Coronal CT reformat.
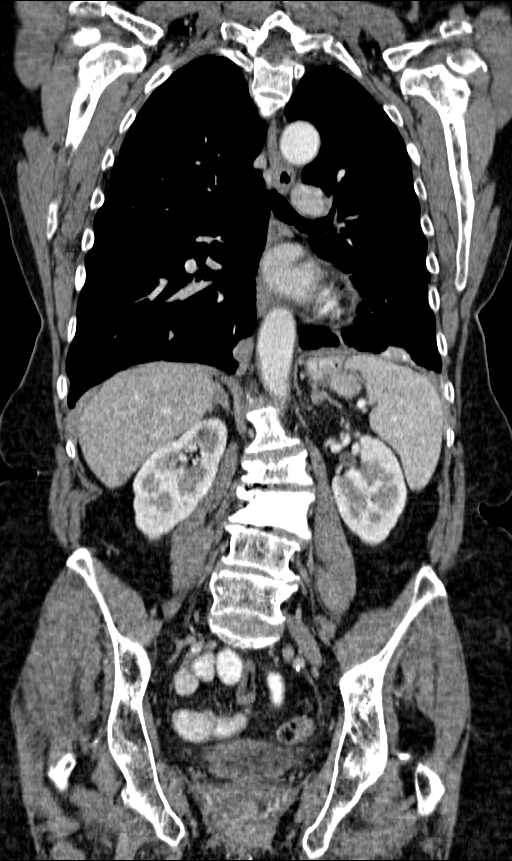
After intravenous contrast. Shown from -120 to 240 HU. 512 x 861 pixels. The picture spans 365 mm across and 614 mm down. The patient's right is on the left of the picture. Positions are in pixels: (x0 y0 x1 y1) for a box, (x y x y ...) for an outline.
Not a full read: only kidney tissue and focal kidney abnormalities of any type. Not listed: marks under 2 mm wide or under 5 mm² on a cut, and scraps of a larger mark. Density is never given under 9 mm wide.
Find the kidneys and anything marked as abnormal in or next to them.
The right renal parenchyma is at (131 417 229 541). Left kidney (330 434 409 547).
The right kidney has a focal abnormality of 9 x 7 mm, upper pole, at (197 428 211 439).
The left kidney shows no marked focal abnormality here.